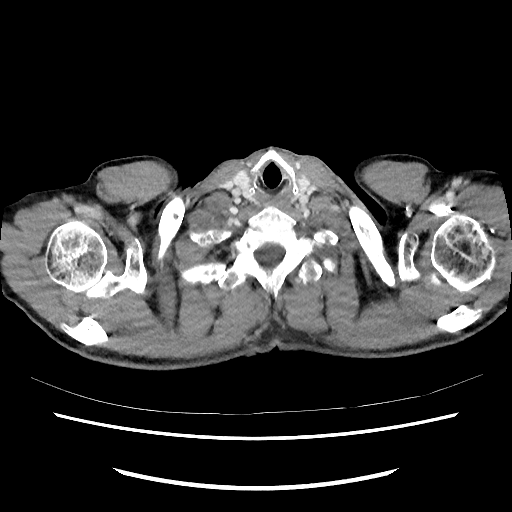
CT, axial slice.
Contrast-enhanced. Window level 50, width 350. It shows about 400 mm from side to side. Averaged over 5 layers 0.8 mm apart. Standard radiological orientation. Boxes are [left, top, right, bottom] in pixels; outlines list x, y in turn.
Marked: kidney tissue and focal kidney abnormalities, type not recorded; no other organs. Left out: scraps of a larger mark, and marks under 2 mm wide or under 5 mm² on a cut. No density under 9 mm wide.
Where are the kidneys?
The slice lies above the level of the kidneys, by about 28 cm; no kidney tissue is cut.
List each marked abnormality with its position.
None.